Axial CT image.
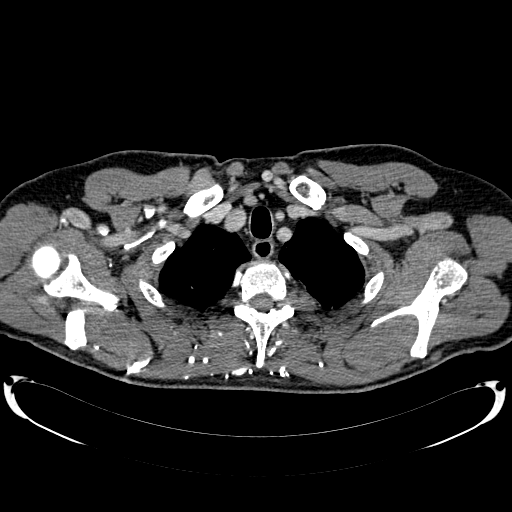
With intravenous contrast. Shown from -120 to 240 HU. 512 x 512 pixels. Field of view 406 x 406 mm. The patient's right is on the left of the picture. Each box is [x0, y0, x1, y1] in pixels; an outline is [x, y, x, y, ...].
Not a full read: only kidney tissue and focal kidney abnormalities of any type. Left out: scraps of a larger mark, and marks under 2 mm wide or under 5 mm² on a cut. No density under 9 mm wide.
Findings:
This slice is about 27 cm above the level of the kidneys and shows no kidney.